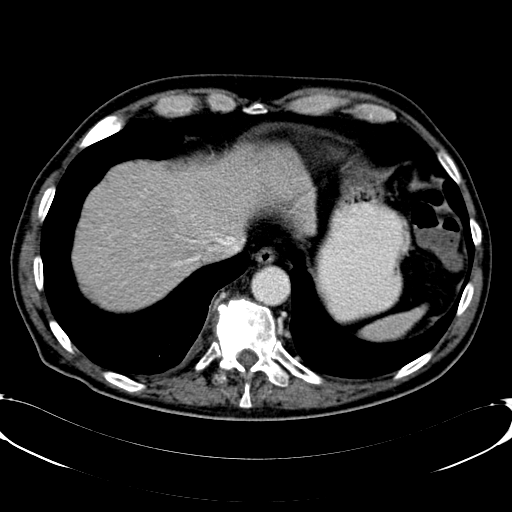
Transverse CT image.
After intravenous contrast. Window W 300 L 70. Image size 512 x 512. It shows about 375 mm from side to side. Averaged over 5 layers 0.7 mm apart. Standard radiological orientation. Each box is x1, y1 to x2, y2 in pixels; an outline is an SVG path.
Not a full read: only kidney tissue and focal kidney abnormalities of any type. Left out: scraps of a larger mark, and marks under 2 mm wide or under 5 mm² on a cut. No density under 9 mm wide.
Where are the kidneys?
No kidney is on this slice, which lies about 5 cm above the level of the kidneys.
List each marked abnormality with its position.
None.